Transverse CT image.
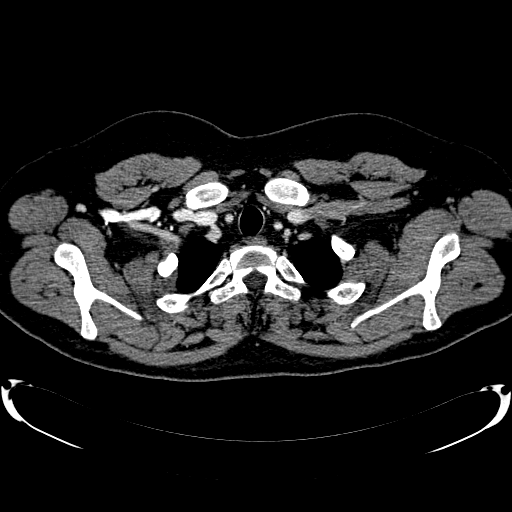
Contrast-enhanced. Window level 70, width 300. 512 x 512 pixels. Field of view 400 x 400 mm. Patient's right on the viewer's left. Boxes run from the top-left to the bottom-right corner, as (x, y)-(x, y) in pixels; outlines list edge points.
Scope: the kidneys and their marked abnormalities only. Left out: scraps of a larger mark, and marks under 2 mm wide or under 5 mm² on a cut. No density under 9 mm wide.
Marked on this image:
This slice is about 27 cm above the level of the kidneys and shows no kidney.